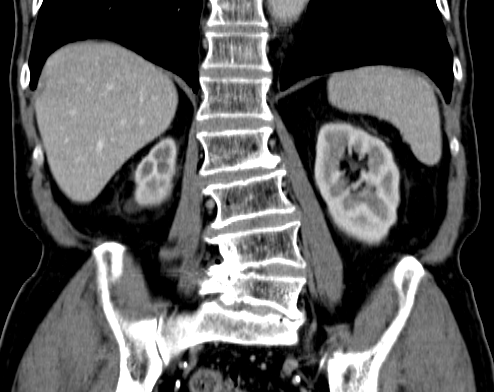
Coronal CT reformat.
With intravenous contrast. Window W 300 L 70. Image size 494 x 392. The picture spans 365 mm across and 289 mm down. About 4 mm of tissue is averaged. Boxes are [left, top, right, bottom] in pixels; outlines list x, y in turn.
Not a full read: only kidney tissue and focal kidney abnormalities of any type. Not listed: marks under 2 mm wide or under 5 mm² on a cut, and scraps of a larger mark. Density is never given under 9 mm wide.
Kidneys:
Right kidney [133, 135, 179, 208]. The left renal parenchyma is at [313, 120, 402, 244].
The right kidney has a lesion of 12 x 11 mm, at [123, 198, 140, 216]; mean about 0 HU, near water density.
The left kidney shows no marked lesion here.